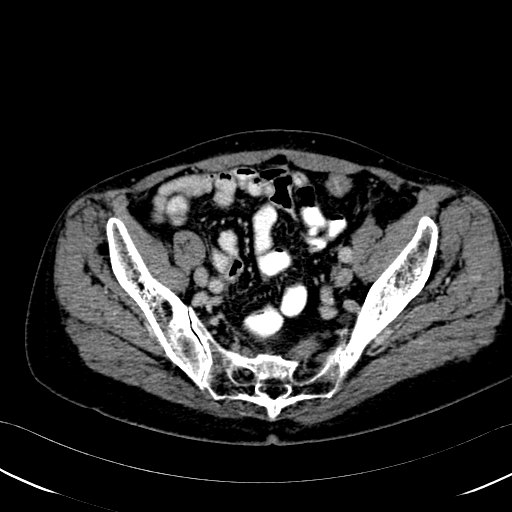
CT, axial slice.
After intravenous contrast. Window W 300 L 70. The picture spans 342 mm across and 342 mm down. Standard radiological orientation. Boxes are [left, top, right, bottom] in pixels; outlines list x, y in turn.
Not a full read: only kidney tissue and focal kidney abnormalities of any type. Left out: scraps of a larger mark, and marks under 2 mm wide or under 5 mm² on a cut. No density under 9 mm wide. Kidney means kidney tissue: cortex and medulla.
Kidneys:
This slice is about 8 cm below the level of the kidneys and shows no kidney.